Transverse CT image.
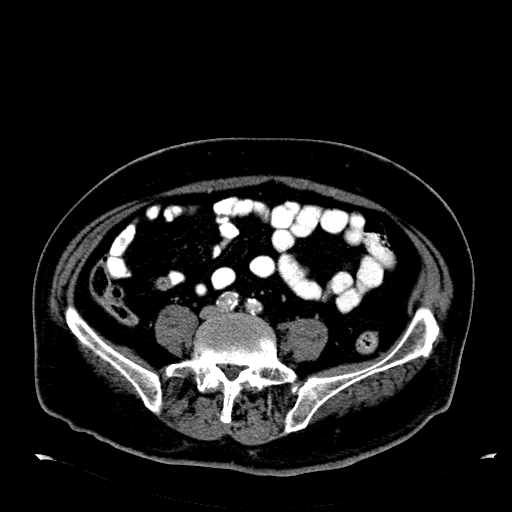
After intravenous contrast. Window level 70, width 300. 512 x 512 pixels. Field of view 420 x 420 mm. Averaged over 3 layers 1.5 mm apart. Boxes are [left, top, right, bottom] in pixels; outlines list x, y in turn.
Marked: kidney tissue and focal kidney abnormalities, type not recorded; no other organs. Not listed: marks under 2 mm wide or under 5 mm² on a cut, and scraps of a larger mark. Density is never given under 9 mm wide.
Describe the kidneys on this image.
The slice lies below the level of the kidneys, by about 6 cm; no kidney tissue is cut.